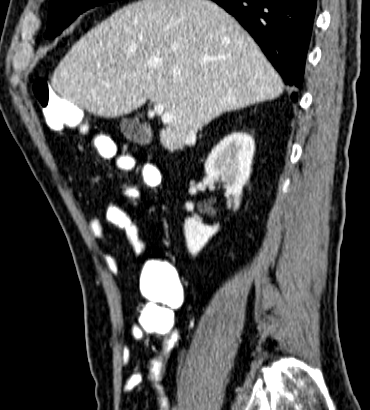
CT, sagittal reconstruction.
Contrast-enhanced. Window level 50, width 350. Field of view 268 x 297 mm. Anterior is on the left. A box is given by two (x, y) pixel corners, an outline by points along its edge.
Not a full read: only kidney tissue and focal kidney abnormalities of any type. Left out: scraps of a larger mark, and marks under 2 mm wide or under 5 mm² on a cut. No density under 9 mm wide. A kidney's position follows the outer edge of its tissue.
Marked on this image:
Right kidney tissue: in two parts, outline (191, 217) (197, 217) (208, 228) (210, 226) (216, 226) (218, 228) (214, 234) (212, 234) (209, 237) (204, 246) (195, 253) (191, 252) (190, 248) (188, 246) (186, 236) (186, 229) (185, 228) (185, 222) and outline (234, 131) (243, 132) (251, 137) (253, 141) (253, 155) (251, 171) (249, 173) (248, 180) (244, 188) (239, 194) (230, 195) (226, 192) (226, 190) (223, 188) (223, 186) (218, 180) (215, 178) (210, 178) (208, 176) (206, 173) (206, 162) (209, 158) (209, 155) (215, 147).
The right kidney shows no marked lesion here.